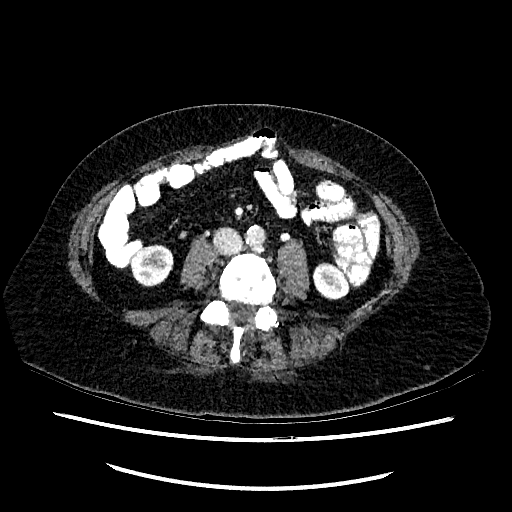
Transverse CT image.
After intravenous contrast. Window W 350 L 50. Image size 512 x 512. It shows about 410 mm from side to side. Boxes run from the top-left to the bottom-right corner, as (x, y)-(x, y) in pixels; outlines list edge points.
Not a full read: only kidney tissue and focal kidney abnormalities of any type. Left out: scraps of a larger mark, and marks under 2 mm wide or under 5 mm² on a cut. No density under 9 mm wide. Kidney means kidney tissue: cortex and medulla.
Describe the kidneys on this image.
Right kidney (130, 243)-(175, 288); the slice crosses its lower third. Left kidney (311, 262)-(350, 300), at the level of its lower third.
No focal abnormality is marked in either kidney on this image.